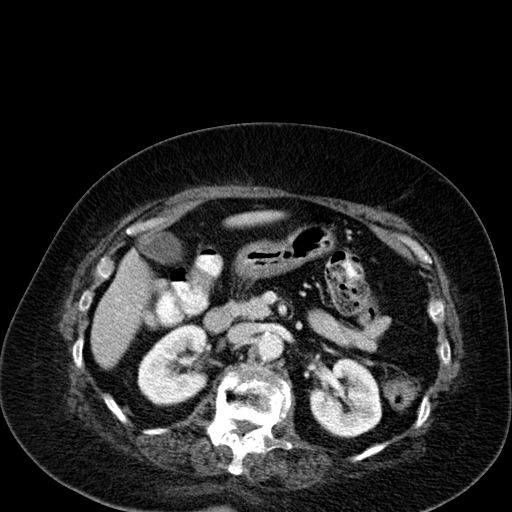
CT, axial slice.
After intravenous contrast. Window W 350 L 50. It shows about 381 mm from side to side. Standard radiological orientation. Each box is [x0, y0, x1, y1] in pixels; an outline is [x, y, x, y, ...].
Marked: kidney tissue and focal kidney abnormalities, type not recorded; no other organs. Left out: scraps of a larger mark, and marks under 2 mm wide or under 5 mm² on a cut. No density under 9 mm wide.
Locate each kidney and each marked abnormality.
The right renal parenchyma is at [136, 325, 209, 406], at the level of its interpolar region. The left renal parenchyma is at [308, 358, 384, 439].
No abnormality is recorded in either kidney on this cut.